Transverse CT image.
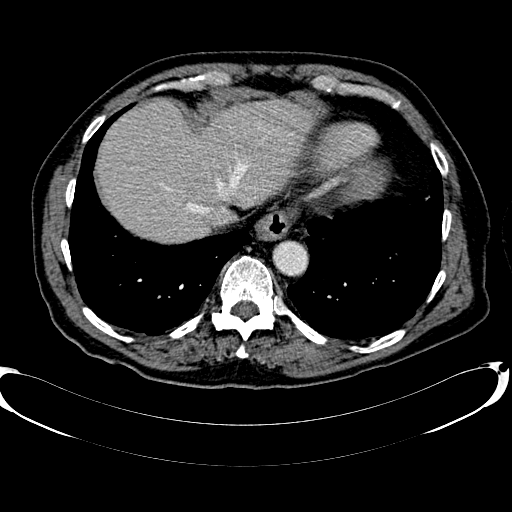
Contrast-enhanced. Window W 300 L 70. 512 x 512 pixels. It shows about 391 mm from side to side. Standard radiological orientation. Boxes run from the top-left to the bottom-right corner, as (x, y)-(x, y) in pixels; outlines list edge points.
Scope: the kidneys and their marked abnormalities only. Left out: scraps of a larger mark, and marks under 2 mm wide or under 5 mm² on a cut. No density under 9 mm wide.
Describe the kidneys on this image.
The slice lies above the level of the kidneys, by roughly 5 cm; no kidney tissue is cut.